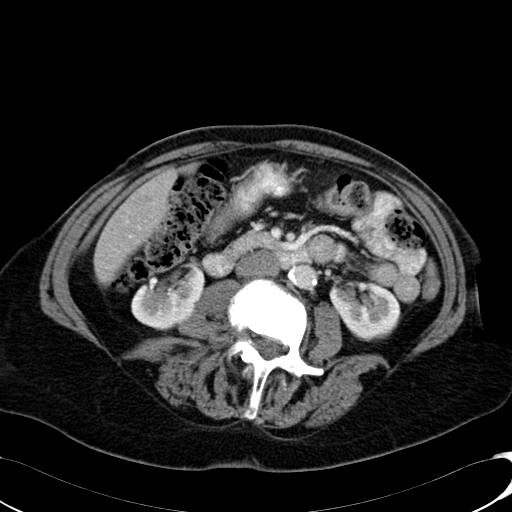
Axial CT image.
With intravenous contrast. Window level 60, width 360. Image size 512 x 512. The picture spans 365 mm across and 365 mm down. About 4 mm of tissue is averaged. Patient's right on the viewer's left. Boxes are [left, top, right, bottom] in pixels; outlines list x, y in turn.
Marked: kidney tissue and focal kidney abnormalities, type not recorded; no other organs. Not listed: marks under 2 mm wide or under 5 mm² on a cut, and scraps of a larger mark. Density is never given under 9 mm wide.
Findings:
Right kidney tissue: outline [192, 265, 198, 265, 198, 267, 202, 271, 203, 289, 198, 306, 196, 307, 196, 310, 191, 317, 183, 321, 182, 323, 175, 325, 174, 327, 167, 328, 166, 330, 161, 330, 160, 328, 155, 327, 149, 327, 148, 325, 143, 324, 141, 321, 137, 320, 132, 312, 132, 302, 136, 293, 143, 286, 154, 288, 155, 290, 164, 288, 176, 289, 178, 287, 178, 279, 183, 278, 191, 270]. Left kidney tissue: outline [373, 283, 374, 285, 379, 285, 389, 290, 391, 294, 396, 297, 398, 303, 400, 304, 400, 318, 398, 319, 396, 328, 386, 337, 363, 339, 356, 337, 346, 327, 344, 321, 339, 316, 338, 311, 335, 309, 334, 305, 331, 302, 330, 293, 332, 288, 345, 290, 347, 295, 353, 297, 360, 304, 362, 304, 365, 296, 368, 295, 368, 286], cut through its lower pole.
No focal abnormality is marked in either kidney on this image.